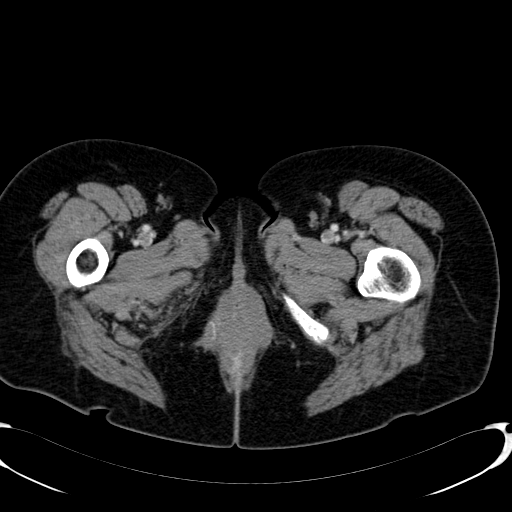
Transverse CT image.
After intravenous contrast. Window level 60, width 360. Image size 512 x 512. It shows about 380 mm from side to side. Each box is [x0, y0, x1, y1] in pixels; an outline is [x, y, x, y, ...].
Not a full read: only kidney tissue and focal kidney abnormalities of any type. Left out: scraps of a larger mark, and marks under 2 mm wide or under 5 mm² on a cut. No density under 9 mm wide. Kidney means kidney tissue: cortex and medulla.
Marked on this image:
The slice lies below the level of the kidneys, by roughly 22 cm; no kidney tissue is cut.